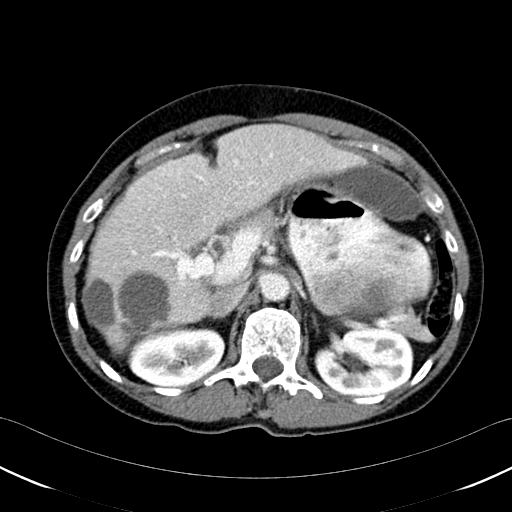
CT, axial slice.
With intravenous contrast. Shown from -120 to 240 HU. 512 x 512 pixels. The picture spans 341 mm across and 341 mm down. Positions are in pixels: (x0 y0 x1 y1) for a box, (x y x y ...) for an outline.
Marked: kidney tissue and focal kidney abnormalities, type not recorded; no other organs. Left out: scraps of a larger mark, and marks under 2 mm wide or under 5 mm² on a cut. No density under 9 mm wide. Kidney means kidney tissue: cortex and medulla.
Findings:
Right kidney tissue: (126 329 227 388), cut through its upper pole. Left kidney (315 327 415 397); the slice crosses its mid portion.
No lesion is recorded in either kidney on this cut.